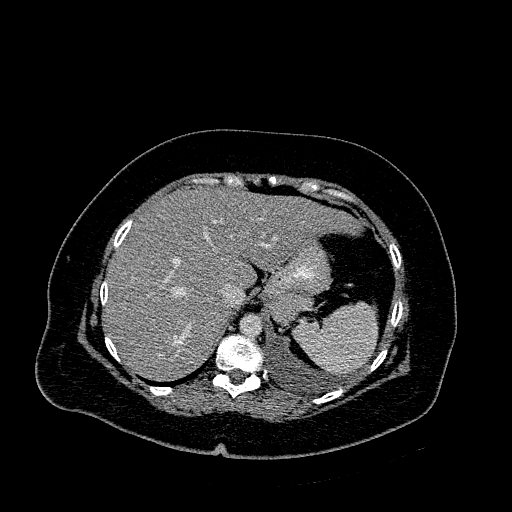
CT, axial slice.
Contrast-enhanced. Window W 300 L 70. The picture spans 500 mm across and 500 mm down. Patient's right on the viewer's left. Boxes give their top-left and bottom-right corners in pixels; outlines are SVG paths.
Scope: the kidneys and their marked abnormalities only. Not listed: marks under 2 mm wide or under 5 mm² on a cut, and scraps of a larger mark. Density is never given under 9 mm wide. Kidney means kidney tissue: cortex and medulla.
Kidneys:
This slice is roughly 3 cm above the level of the kidneys and shows no kidney.